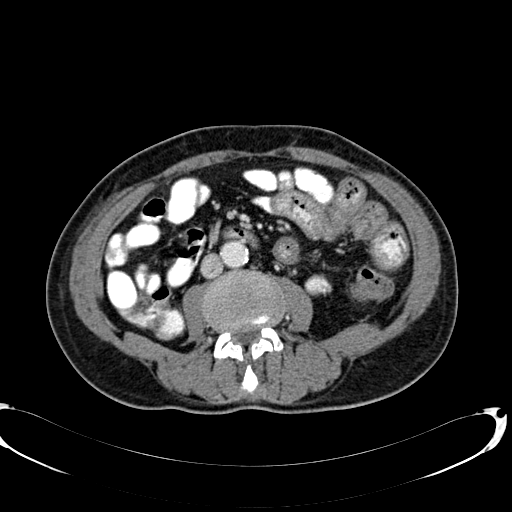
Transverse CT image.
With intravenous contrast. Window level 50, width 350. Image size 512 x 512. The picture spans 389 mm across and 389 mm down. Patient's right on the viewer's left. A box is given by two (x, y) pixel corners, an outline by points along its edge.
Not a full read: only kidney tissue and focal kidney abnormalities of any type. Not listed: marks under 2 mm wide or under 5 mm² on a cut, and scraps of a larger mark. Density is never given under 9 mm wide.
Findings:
No right kidney on this image. Left kidney tissue: (305, 274)-(331, 294), cut through its lower pole.
No focal abnormality is marked in the left kidney on this image.